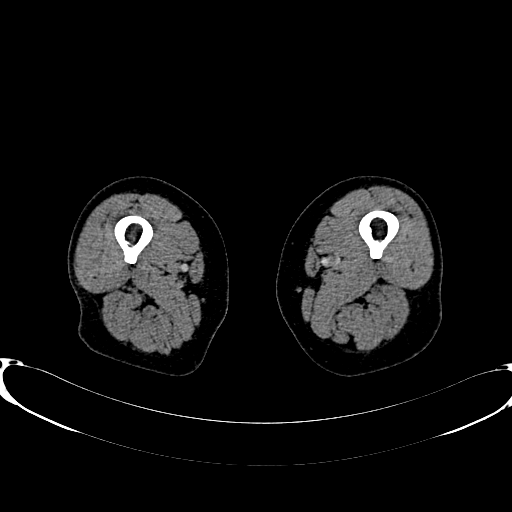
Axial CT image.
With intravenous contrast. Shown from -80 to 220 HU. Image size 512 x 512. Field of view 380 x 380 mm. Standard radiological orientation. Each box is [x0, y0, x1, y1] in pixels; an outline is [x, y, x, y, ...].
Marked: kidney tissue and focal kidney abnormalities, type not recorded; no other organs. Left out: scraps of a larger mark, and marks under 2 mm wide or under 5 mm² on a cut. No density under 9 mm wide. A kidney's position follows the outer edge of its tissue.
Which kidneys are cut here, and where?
No kidney is on this slice, which lies roughly 38 cm below the level of the kidneys.
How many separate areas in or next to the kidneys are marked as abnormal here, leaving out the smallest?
None.